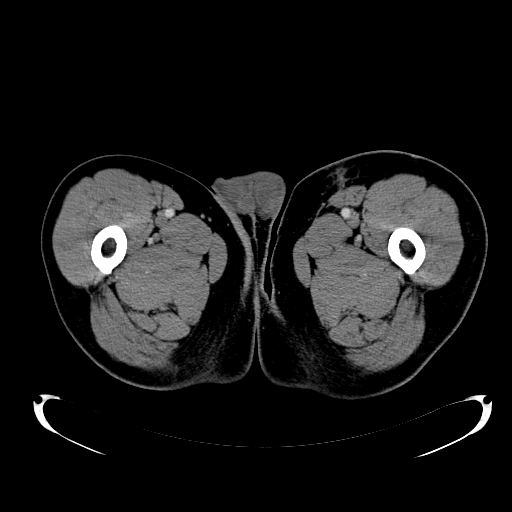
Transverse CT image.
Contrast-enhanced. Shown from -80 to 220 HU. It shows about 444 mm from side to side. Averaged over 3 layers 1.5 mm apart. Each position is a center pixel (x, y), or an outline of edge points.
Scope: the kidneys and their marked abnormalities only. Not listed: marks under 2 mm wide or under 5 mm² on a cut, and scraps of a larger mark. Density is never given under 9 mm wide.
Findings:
The slice lies below the level of the kidneys, by roughly 28 cm; no kidney tissue is cut.